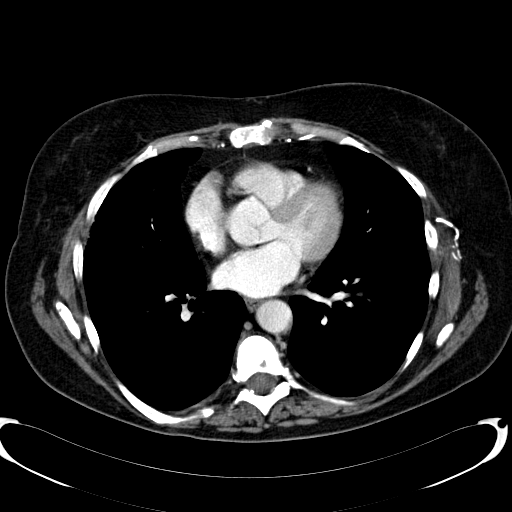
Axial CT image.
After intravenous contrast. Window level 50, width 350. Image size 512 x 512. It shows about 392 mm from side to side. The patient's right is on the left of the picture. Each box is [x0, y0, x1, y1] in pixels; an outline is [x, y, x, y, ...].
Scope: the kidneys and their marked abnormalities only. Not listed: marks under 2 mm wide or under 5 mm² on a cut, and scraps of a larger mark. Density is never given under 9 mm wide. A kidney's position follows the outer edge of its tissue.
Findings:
The slice lies above the level of the kidneys, by roughly 12 cm; no kidney tissue is cut.